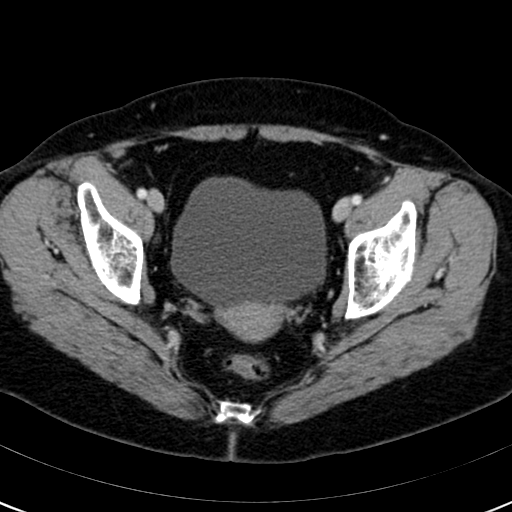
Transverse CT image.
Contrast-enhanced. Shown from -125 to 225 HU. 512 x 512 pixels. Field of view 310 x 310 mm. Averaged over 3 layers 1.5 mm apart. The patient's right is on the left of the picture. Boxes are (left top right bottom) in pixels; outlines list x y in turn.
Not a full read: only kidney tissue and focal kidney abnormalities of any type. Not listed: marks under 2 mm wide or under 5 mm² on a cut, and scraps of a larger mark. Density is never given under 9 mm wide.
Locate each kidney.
This slice is about 17 cm below the level of the kidneys and shows no kidney.
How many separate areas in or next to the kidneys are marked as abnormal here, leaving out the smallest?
None.